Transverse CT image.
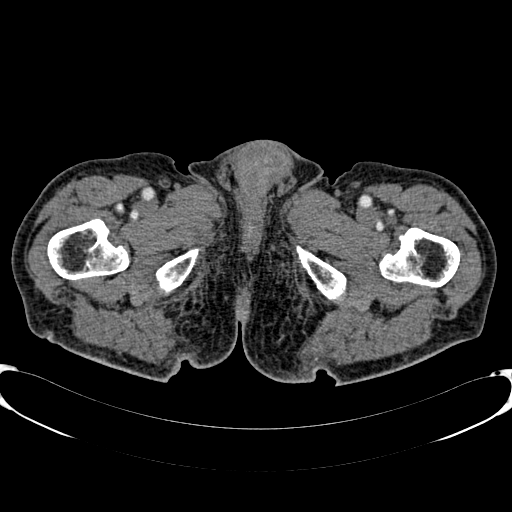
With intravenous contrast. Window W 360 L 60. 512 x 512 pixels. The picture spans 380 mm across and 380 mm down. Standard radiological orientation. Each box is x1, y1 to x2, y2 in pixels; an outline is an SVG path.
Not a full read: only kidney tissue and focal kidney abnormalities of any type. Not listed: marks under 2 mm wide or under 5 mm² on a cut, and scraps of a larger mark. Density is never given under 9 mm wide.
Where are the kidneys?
No kidney is on this slice, which lies about 27 cm below the level of the kidneys.
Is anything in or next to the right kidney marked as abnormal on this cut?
No.
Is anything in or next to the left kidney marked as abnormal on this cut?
No.